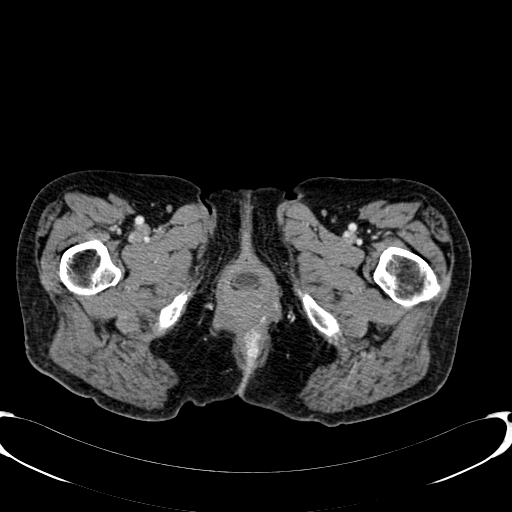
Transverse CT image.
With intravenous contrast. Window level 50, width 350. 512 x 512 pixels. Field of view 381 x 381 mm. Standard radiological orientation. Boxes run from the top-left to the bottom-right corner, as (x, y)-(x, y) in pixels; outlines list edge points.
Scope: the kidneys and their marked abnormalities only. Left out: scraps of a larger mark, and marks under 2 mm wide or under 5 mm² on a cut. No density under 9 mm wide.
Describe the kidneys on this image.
No kidney is on this slice, which lies about 19 cm below the level of the kidney.